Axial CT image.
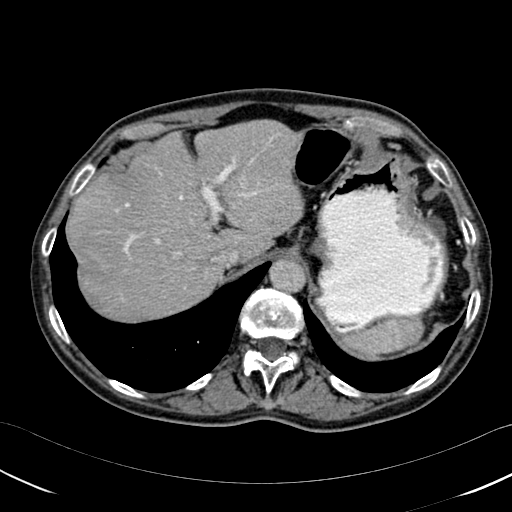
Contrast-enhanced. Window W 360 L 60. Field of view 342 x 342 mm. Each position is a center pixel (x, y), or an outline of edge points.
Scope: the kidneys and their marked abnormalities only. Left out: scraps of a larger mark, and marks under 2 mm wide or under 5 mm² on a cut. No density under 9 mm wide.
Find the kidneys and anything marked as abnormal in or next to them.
The slice lies above the level of the kidneys, by roughly 3 cm; no kidney tissue is cut.